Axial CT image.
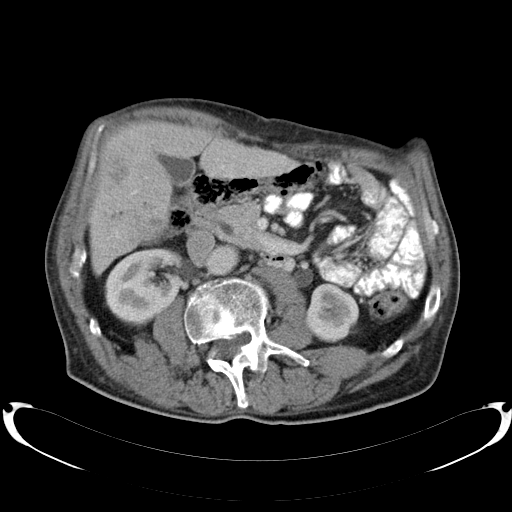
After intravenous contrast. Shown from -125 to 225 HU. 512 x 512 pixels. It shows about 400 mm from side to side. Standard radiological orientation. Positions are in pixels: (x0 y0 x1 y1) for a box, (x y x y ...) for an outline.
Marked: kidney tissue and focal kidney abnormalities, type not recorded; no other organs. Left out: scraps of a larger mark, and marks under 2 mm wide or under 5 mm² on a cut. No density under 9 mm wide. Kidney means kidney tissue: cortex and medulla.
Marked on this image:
The right renal parenchyma is at (104 248 185 326). The left renal parenchyma is at (306 282 361 344), at the level of its lower third.
No focal abnormality is recorded in either kidney on this cut.